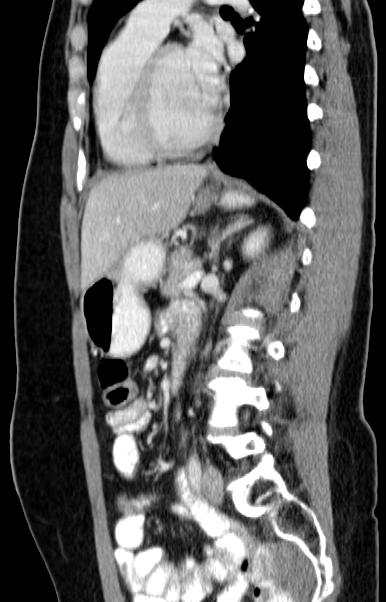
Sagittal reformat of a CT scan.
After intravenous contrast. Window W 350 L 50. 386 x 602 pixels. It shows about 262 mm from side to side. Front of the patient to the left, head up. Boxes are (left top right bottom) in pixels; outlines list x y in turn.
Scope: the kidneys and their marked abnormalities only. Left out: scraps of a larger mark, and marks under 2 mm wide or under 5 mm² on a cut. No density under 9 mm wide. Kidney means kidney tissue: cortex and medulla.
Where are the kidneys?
Left kidney tissue: outline (256 232 266 232 268 236 267 240 268 243 265 248 257 256 247 256 244 253 242 246 245 243 245 241 248 239 249 236).
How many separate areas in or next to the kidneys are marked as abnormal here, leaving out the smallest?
None.
The left kidney shows no marked lesion here.